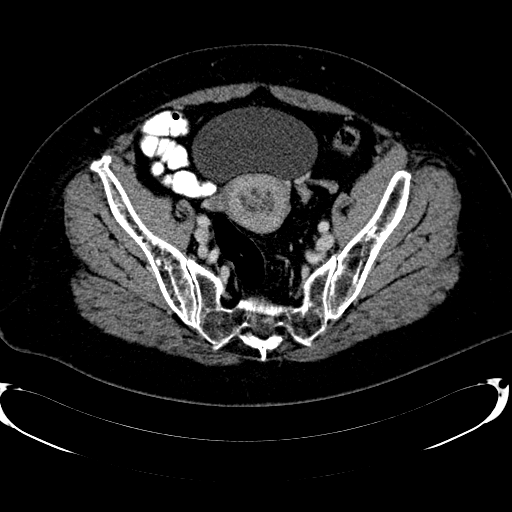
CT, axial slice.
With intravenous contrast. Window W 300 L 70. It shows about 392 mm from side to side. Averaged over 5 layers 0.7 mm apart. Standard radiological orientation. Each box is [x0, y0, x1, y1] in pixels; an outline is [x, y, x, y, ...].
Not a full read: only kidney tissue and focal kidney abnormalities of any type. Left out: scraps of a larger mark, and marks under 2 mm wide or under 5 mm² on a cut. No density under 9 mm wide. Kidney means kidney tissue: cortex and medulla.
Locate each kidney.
This slice is about 10 cm below the level of the kidneys and shows no kidney.
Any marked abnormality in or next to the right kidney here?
No.
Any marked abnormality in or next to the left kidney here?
No.